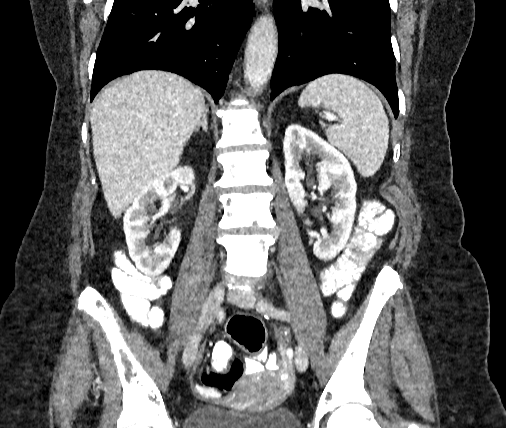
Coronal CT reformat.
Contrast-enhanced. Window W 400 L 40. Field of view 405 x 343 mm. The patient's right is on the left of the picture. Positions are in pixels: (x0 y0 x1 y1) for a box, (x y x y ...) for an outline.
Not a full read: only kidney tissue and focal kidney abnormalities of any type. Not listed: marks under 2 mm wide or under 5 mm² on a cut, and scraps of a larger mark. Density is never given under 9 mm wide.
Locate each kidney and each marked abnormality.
Right kidney (121 165 197 280). The left renal parenchyma is at (281 123 359 262).
No focal abnormality is recorded in the left kidney on this cut.